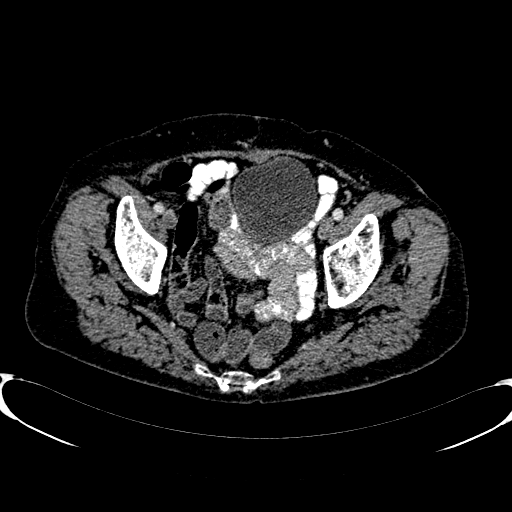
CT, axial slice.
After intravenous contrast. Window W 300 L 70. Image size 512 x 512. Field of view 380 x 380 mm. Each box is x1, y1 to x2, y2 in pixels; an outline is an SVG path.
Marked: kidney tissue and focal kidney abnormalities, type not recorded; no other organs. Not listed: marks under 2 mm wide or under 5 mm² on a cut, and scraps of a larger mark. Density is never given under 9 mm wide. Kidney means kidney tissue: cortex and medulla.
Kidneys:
The slice lies below the level of the kidney, by about 9 cm; no kidney tissue is cut.